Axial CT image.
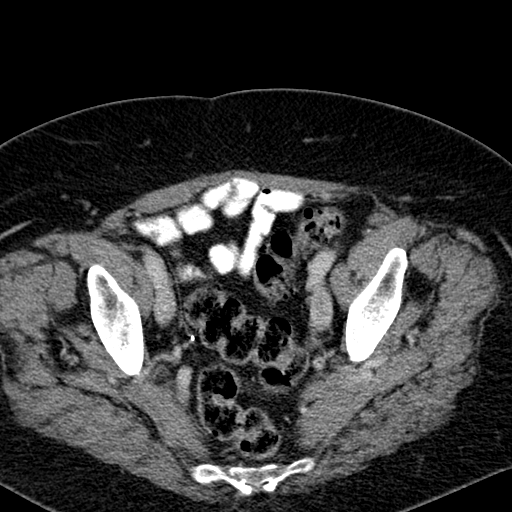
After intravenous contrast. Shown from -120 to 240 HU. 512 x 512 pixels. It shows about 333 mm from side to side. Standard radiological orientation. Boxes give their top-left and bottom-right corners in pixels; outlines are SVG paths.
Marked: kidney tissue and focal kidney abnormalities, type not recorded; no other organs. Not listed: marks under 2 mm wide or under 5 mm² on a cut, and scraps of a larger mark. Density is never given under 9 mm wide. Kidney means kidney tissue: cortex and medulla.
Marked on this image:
No kidney is on this slice, which lies roughly 12 cm below the level of the kidneys.